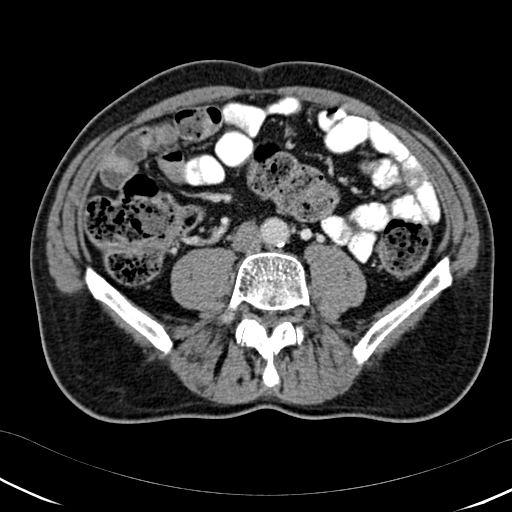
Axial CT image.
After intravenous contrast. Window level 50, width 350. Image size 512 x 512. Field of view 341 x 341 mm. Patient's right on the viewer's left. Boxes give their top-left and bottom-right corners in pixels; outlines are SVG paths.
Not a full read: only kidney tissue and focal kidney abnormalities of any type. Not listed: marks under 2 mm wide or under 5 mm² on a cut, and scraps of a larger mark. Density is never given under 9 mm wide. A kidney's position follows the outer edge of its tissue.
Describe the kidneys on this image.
This slice is about 3 cm below the level of the kidneys and shows no kidney.